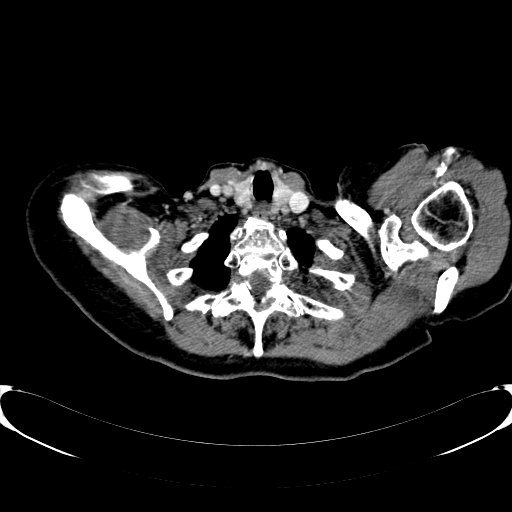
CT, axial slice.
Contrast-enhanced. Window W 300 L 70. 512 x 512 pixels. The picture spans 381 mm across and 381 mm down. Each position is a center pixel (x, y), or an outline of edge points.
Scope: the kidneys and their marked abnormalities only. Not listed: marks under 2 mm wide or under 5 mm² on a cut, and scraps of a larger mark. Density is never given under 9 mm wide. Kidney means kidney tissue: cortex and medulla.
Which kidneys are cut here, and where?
No kidney is on this slice, which lies roughly 20 cm above the level of the kidneys.
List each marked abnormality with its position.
None.